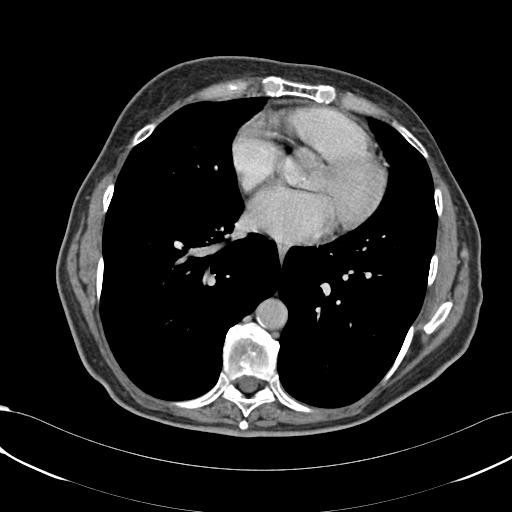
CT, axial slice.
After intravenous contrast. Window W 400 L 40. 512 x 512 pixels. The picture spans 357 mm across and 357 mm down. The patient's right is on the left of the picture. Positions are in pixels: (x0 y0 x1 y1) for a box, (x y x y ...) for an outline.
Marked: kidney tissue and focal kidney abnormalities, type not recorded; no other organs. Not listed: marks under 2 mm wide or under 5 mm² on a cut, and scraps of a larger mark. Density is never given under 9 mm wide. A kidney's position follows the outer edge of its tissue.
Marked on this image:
No kidney is on this slice, which lies roughly 13 cm above the level of the kidneys.